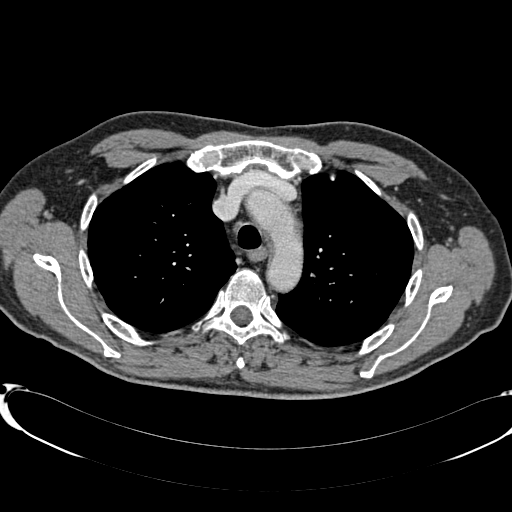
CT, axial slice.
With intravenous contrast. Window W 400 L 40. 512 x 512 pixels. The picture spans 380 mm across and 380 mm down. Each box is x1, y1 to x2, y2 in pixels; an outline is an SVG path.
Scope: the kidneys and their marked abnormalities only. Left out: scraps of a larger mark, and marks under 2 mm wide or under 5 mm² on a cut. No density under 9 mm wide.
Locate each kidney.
No kidney is on this slice, which lies about 25 cm above the level of the kidney.
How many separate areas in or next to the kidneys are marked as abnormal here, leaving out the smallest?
None.